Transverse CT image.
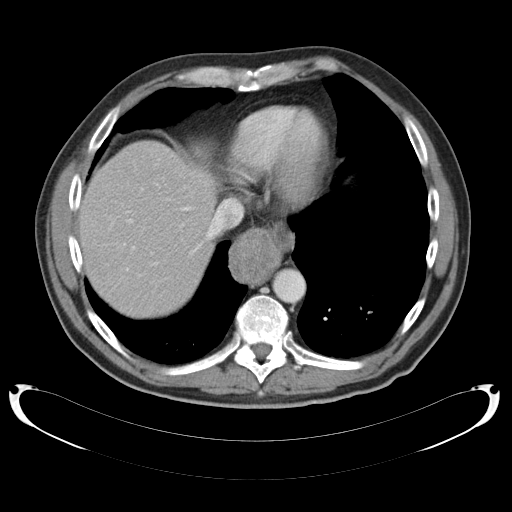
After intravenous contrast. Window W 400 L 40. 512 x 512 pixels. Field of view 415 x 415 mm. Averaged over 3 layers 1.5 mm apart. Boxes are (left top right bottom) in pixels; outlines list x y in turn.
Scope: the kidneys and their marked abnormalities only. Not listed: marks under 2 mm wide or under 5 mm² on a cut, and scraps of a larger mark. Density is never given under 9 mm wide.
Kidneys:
The slice lies above the level of the kidneys, by roughly 6 cm; no kidney tissue is cut.